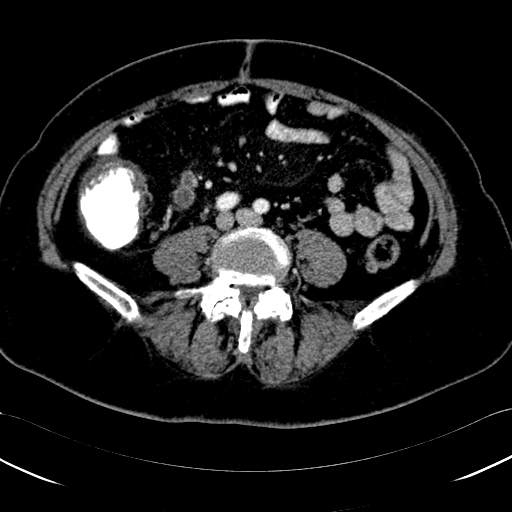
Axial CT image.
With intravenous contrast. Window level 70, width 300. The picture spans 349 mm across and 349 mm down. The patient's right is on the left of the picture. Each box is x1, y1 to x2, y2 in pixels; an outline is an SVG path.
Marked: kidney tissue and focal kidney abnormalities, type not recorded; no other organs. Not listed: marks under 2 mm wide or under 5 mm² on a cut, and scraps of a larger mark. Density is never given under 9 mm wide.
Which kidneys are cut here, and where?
No kidney is on this slice, which lies less than 3 cm below the level of the kidneys.
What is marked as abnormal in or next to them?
None.